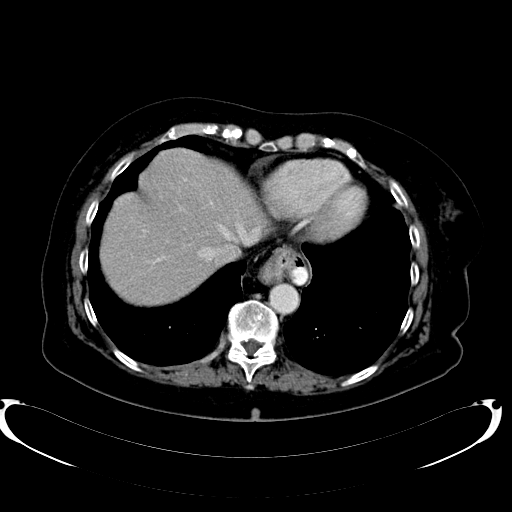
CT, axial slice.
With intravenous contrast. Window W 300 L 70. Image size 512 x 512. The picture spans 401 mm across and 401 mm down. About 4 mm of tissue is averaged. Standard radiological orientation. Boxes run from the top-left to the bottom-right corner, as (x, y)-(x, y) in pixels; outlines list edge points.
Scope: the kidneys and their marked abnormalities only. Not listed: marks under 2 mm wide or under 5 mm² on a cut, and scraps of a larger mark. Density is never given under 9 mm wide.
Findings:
This slice is about 4 cm above the level of the kidneys and shows no kidney.